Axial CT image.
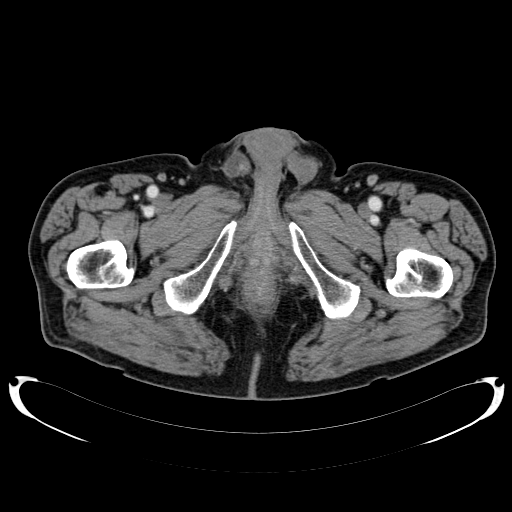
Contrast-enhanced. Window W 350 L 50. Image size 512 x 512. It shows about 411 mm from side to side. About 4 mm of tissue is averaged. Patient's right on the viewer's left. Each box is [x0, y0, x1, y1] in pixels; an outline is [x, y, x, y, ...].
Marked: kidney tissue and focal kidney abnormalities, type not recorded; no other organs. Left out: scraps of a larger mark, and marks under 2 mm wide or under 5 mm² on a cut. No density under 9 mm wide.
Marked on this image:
The slice lies below the level of the kidneys, by roughly 21 cm; no kidney tissue is cut.